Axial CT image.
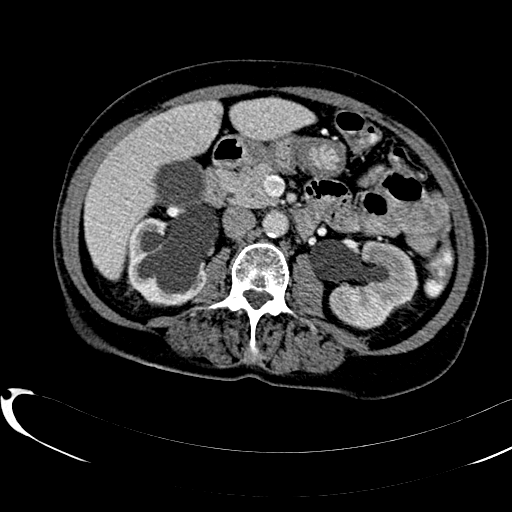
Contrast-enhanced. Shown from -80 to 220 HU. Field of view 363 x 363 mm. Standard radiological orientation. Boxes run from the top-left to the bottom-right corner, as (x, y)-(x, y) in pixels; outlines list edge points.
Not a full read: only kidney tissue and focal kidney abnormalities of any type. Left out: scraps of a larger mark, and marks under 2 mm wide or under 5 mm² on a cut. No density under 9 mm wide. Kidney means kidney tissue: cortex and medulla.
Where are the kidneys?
The right renal parenchyma is at (127, 216)-(209, 306). The left renal parenchyma is at (327, 239)-(419, 331), at the level of its middle third.
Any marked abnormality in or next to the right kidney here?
No. No focal abnormality is marked in the right kidney on this image.
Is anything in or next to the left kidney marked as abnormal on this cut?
No. The left kidney shows no marked focal lesion here.